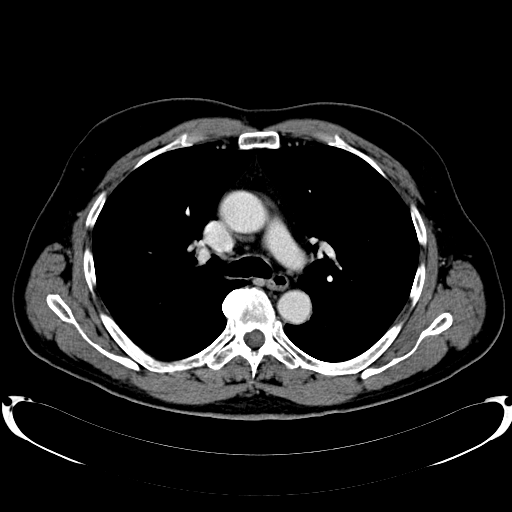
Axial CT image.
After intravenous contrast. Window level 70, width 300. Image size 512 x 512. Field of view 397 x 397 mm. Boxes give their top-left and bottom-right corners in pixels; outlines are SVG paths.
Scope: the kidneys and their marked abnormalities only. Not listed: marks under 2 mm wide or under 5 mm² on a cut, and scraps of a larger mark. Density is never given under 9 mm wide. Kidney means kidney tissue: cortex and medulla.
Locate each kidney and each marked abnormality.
The slice lies above the level of the kidneys, by roughly 18 cm; no kidney tissue is cut.